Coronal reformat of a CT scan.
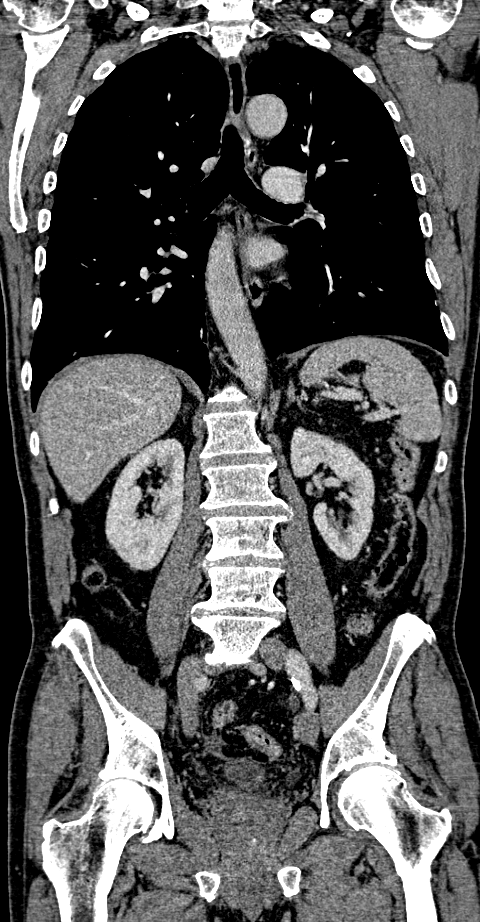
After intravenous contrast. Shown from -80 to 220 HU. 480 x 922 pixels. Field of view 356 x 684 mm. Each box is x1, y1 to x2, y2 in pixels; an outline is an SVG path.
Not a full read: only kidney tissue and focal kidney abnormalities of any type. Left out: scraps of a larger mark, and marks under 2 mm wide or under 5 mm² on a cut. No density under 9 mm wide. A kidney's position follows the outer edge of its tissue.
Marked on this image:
Right kidney tissue: outline M168 439L178 440L185 453V463L183 465V472L185 474V488L183 490V501L185 504L183 509V517L175 531L172 542L158 565L152 569H141L125 562L112 547L106 535L107 511L110 505V499L114 485L120 474L132 459L150 444L157 441Z. Left kidney tissue: outline M299 428H303L312 434L329 437L335 442L345 446L367 465L374 477L375 495L373 507V522L361 552L352 561H344L343 558L336 553L324 540L314 518L317 504L324 503L327 505L328 508L327 516L340 524L344 529H346L352 523L347 516L354 511L353 508L350 505V486L347 482L338 478L325 464L318 465L313 471L306 476H298L293 471V467L291 464V443L296 430Z.
No abnormality is recorded in either kidney on this cut.